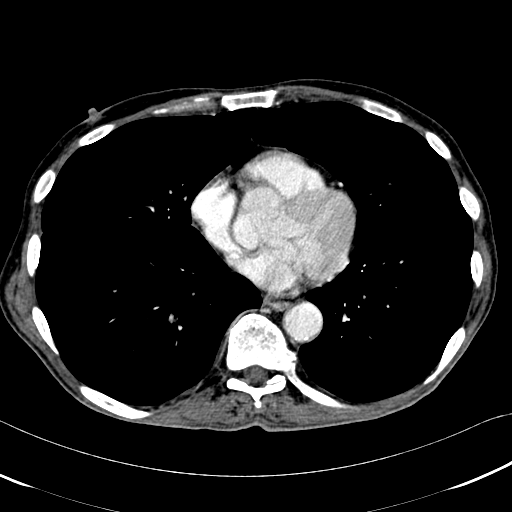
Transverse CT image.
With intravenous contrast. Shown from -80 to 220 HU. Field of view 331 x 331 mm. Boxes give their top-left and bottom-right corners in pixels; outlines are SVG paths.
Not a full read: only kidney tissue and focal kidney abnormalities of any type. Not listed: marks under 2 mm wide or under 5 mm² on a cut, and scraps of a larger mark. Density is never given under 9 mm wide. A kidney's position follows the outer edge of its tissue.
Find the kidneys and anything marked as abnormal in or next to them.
The slice lies above the level of the kidneys, by roughly 7 cm; no kidney tissue is cut.